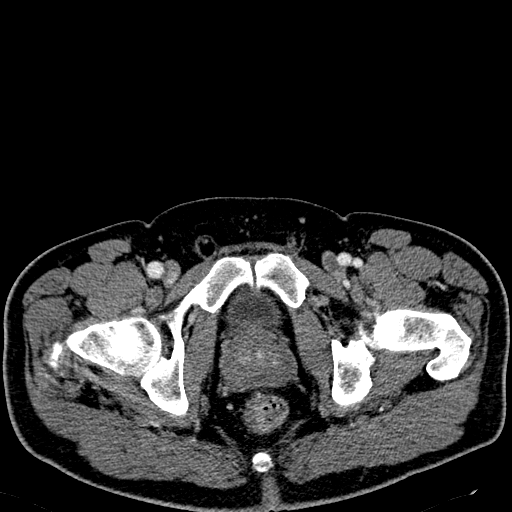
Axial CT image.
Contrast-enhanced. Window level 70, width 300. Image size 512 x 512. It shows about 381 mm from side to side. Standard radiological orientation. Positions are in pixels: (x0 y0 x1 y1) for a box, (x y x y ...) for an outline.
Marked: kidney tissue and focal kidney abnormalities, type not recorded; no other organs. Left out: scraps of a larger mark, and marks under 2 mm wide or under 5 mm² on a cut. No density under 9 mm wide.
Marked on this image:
No kidney is on this slice, which lies about 21 cm below the level of the kidneys.